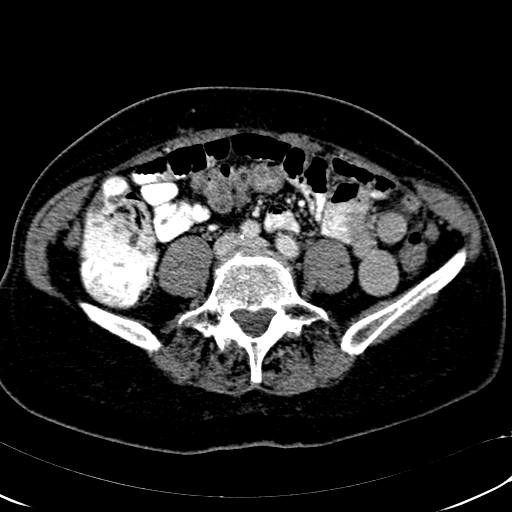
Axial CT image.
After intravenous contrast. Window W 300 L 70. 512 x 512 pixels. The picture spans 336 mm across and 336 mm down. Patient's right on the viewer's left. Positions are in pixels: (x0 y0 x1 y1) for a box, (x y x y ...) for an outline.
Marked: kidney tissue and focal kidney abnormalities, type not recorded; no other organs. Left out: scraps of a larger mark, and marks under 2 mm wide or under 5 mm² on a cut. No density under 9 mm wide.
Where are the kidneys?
This slice is about 3 cm below the level of the kidneys and shows no kidney.
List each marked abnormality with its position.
None.